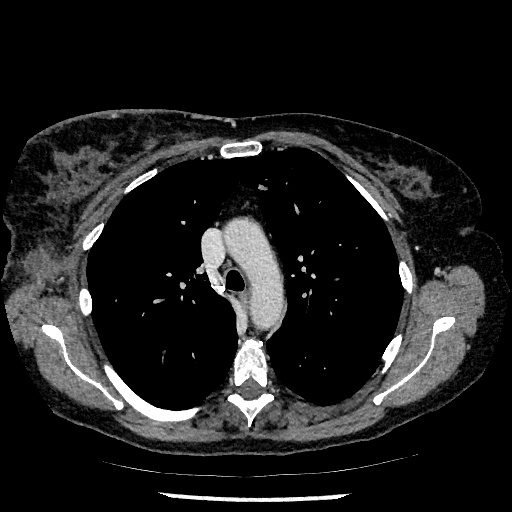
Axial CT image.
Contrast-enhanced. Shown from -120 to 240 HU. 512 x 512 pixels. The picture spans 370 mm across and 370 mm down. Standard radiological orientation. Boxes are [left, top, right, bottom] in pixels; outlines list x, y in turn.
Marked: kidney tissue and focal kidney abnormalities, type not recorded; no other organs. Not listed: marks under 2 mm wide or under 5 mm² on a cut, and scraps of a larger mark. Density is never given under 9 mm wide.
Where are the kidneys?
No kidney is on this slice, which lies about 19 cm above the level of the kidneys.
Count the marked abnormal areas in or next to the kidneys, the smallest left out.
None.